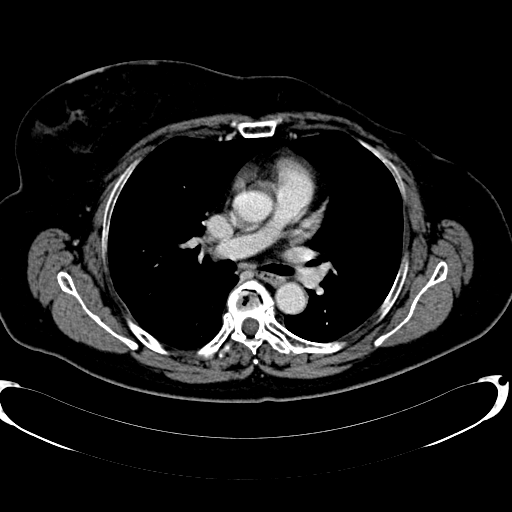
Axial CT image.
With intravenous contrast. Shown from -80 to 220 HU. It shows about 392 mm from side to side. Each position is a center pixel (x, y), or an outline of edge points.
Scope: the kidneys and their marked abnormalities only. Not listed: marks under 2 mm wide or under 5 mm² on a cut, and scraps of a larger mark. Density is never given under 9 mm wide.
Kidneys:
The slice lies above the level of the kidneys, by roughly 13 cm; no kidney tissue is cut.